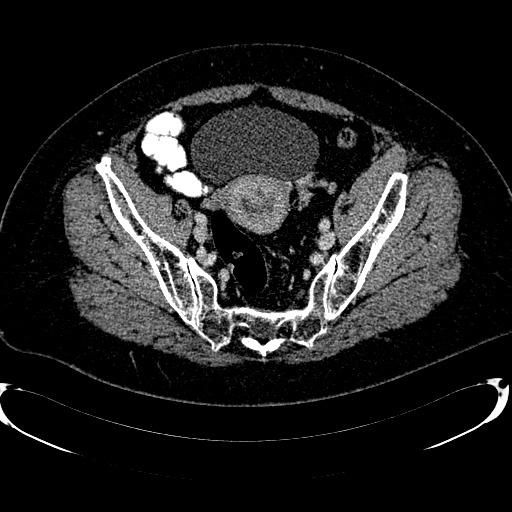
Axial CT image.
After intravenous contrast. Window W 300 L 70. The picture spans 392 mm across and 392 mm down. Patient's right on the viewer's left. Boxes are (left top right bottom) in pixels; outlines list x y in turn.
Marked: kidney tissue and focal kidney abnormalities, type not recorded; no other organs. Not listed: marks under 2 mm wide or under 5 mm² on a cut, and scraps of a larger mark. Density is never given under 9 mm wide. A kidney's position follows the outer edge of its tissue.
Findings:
The slice lies below the level of the kidneys, by about 10 cm; no kidney tissue is cut.